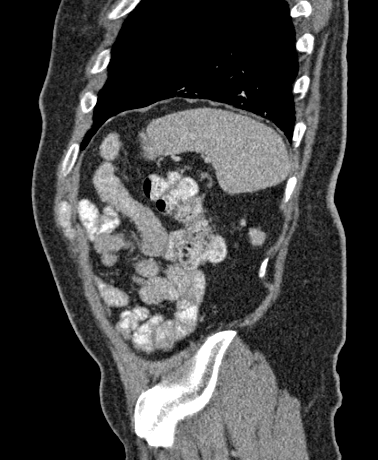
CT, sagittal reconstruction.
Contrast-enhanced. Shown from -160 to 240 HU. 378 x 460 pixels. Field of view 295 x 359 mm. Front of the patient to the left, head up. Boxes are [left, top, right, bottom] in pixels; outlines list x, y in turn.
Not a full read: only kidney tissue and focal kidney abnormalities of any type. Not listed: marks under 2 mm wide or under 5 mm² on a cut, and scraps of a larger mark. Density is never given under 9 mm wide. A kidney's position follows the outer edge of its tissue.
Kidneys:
No left kidney tissue is outlined on this cut, only the abnormality.
| Finding | Site and notes | Size | Density | Location |
|---|---|---|---|---|
| abnormality, left kidney | - | 16 mm | - | [248, 225, 266, 247] |